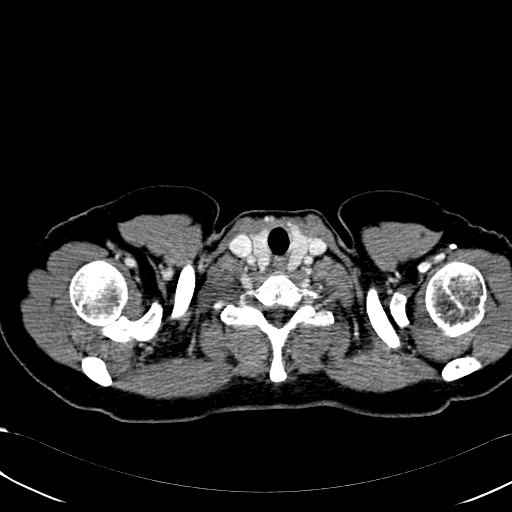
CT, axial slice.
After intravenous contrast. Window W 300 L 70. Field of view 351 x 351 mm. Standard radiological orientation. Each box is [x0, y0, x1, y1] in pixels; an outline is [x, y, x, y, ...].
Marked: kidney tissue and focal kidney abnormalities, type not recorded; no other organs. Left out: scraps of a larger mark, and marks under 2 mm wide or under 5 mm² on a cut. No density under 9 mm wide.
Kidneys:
The slice lies above the level of the kidneys, by roughly 24 cm; no kidney tissue is cut.